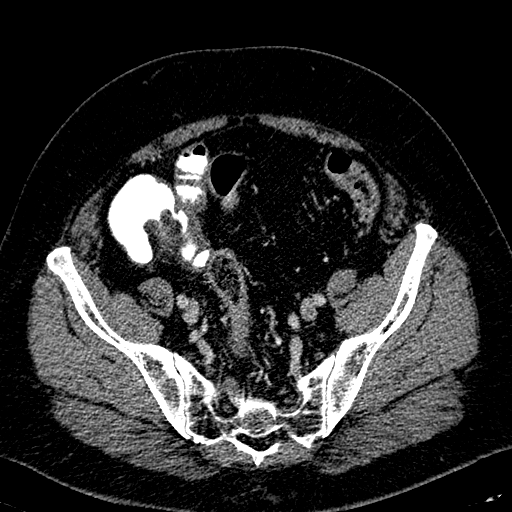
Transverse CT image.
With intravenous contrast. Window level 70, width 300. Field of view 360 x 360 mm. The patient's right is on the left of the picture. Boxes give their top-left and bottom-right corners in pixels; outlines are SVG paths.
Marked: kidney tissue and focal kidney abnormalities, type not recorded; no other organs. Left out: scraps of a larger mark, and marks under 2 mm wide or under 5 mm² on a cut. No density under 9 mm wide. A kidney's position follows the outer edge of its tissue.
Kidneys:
The slice lies below the level of the kidneys, by roughly 11 cm; no kidney tissue is cut.